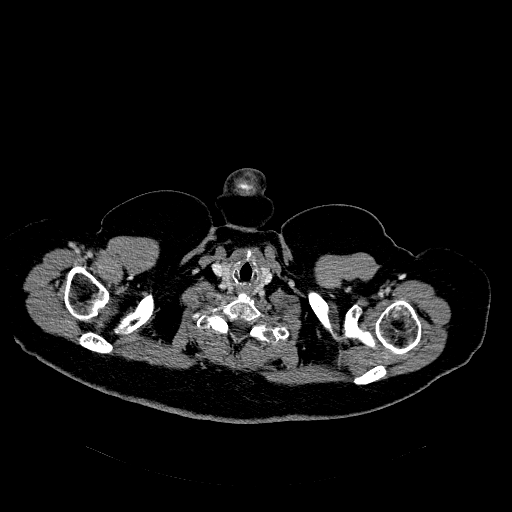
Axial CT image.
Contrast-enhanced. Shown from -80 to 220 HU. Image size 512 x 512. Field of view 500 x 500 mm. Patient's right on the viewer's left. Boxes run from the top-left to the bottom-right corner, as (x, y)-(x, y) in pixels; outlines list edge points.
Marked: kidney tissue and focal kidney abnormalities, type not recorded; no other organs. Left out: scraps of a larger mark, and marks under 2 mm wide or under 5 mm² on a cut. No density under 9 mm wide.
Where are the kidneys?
No kidney is on this slice, which lies roughly 26 cm above the level of the kidneys.
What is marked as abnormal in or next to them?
None.